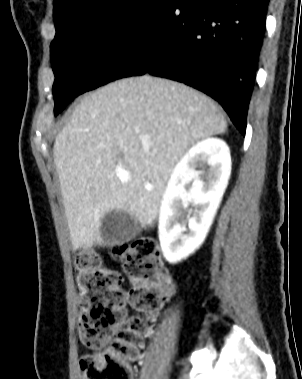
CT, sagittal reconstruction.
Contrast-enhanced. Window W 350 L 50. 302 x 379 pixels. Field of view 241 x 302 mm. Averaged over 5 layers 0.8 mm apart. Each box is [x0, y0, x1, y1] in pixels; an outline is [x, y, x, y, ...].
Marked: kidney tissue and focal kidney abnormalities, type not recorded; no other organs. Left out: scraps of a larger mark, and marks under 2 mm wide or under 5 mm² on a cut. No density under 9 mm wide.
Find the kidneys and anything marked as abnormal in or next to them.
Right kidney tissue: outline [205, 138, 219, 138, 229, 147, 232, 160, 231, 175, 228, 180, 223, 194, 223, 198, 219, 204, 212, 225, 199, 248, 182, 261, 178, 263, 169, 263, 166, 261, 164, 257, 158, 237, 159, 213, 162, 203, 162, 197, 177, 163, 198, 142, 202, 141].
The right kidney shows no marked lesion here.